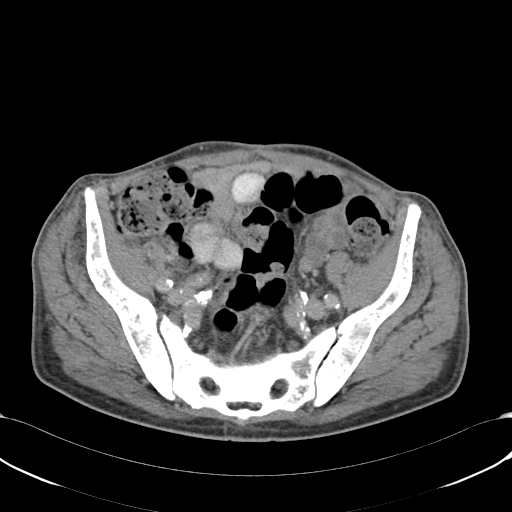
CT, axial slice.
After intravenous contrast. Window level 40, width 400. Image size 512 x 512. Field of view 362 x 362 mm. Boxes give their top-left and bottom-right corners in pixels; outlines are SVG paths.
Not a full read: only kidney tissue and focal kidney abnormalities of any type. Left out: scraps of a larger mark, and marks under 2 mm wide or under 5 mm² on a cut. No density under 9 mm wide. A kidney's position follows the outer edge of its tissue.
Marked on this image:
The slice lies below the level of the kidneys, by about 9 cm; no kidney tissue is cut.